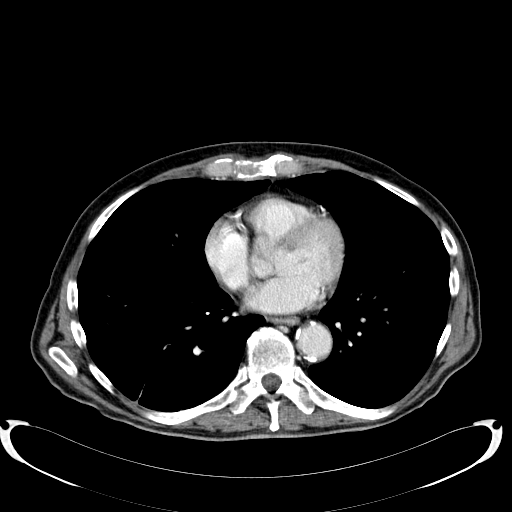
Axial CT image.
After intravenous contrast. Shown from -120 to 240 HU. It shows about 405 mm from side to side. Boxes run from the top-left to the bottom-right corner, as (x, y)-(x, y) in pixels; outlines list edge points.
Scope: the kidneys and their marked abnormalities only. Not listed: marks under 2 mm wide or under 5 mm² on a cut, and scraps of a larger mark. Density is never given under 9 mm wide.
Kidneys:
This slice is roughly 12 cm above the level of the kidney and shows no kidney.